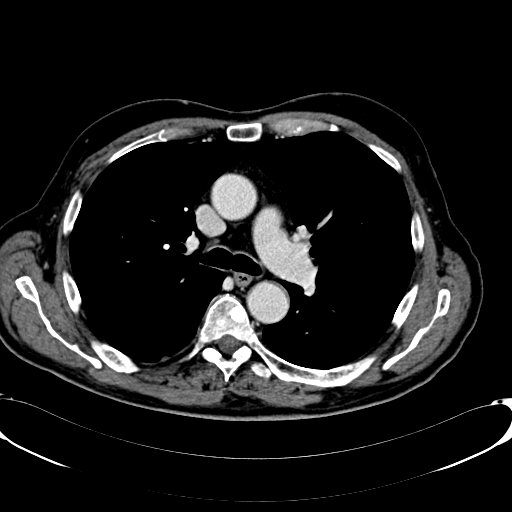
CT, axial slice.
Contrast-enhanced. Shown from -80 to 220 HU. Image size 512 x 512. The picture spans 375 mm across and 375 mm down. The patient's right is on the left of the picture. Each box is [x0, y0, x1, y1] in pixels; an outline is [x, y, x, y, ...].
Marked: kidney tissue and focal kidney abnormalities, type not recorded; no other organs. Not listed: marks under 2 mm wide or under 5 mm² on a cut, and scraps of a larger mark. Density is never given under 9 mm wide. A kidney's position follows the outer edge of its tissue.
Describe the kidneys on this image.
This slice is roughly 17 cm above the level of the kidneys and shows no kidney.